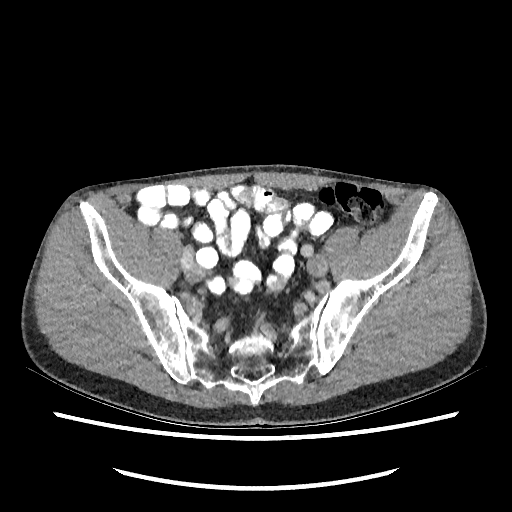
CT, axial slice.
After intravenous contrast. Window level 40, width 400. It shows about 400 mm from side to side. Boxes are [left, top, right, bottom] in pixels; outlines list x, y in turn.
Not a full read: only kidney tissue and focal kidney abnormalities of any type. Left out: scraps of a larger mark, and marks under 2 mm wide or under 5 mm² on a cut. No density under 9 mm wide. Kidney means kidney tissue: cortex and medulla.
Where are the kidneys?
The slice lies below the level of the kidneys, by about 12 cm; no kidney tissue is cut.
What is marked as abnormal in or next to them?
None.